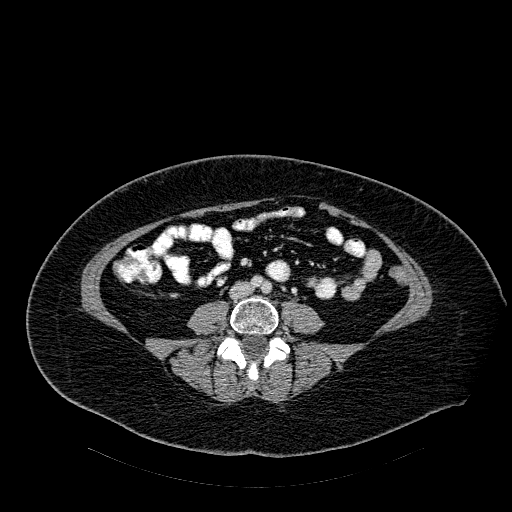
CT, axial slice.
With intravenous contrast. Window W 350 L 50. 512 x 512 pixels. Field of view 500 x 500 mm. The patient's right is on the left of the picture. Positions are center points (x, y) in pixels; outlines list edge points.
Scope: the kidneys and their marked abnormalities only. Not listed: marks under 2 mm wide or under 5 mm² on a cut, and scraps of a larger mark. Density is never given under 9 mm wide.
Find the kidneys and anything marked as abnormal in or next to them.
This slice is about 3 cm below the level of the kidneys and shows no kidney.